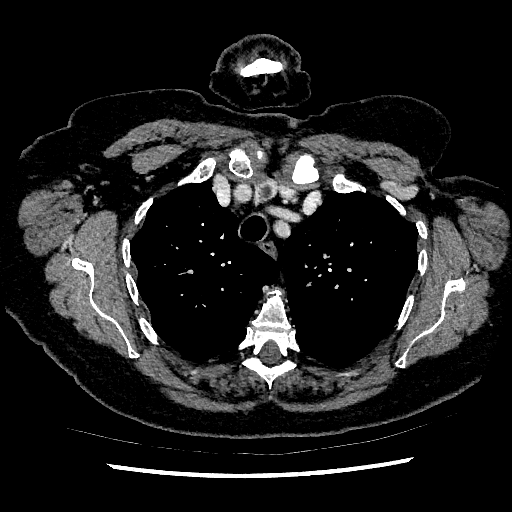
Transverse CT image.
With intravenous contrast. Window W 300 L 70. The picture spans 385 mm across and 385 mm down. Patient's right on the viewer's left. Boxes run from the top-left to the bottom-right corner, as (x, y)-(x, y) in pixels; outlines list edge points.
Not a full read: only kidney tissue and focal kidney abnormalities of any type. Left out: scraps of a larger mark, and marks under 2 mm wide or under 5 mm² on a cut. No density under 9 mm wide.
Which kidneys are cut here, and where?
No kidney is on this slice, which lies roughly 15 cm above the level of the kidneys.
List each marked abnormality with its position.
None.